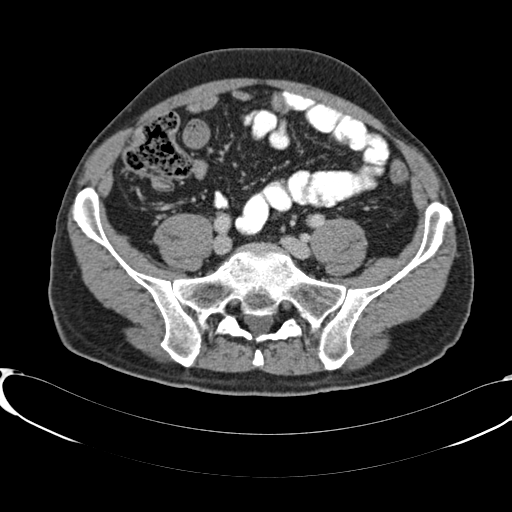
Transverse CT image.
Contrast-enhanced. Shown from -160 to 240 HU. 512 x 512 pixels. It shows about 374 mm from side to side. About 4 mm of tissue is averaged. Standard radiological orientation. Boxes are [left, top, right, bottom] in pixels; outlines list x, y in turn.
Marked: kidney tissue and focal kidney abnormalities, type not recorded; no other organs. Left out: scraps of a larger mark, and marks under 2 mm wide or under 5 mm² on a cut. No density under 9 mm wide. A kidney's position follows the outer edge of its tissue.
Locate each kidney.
No kidney is on this slice, which lies roughly 8 cm below the level of the kidneys.
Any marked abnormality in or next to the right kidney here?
No.
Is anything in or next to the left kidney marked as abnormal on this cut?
No.